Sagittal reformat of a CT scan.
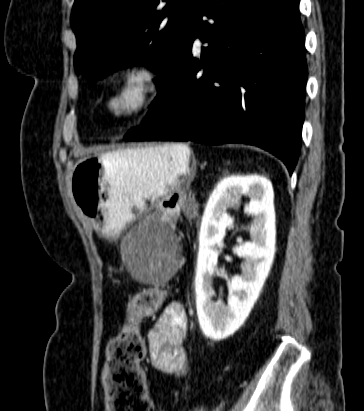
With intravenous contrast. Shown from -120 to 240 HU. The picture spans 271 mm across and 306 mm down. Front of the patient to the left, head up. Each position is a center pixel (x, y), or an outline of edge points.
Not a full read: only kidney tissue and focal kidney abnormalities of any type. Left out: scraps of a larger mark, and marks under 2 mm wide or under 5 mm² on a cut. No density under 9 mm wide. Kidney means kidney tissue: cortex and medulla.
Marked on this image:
Left kidney tissue: outline (254, 173) (258, 175) (265, 175) (268, 177) (273, 186) (275, 212) (275, 252) (273, 264) (270, 267) (269, 274) (266, 277) (265, 284) (262, 287) (262, 290) (245, 322) (230, 337) (223, 341) (212, 341) (203, 335) (199, 325) (199, 319) (196, 310) (195, 274) (196, 269) (198, 267) (200, 224) (203, 219) (203, 214) (206, 208) (208, 198) (221, 179) (229, 175) (252, 175).
The left kidney shows no marked abnormality here.